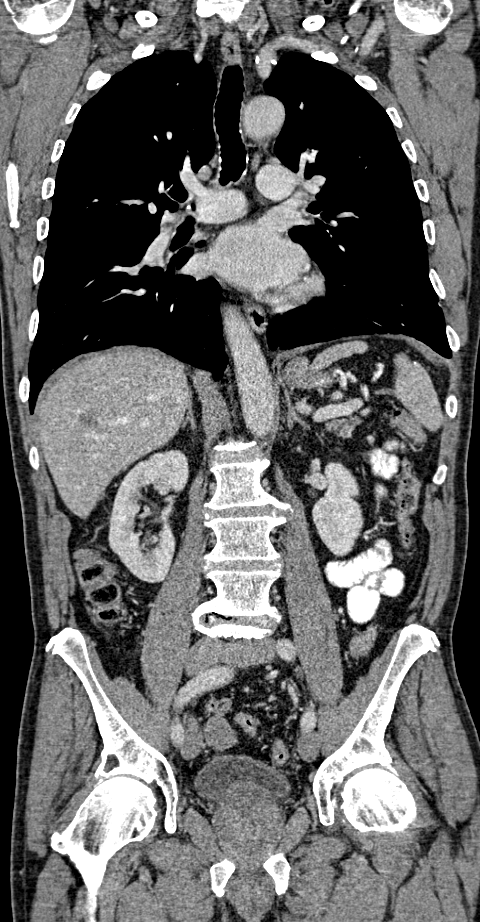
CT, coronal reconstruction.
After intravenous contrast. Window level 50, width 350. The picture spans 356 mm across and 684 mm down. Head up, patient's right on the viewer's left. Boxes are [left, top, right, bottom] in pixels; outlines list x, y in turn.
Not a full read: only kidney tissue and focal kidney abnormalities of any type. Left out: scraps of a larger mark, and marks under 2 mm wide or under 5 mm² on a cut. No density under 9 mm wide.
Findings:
Right kidney [107, 448, 190, 585]. Left kidney tissue: [310, 461, 365, 558].
No focal abnormality is marked in either kidney on this image.